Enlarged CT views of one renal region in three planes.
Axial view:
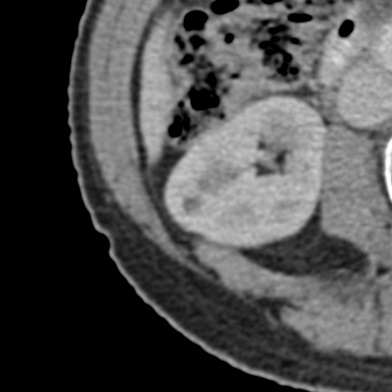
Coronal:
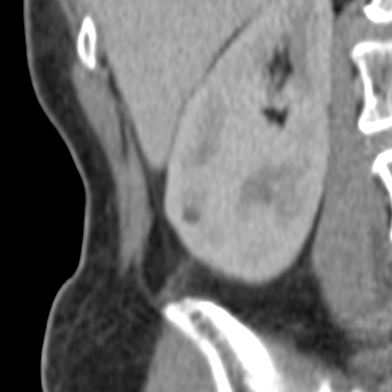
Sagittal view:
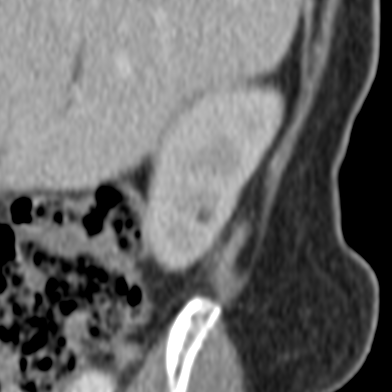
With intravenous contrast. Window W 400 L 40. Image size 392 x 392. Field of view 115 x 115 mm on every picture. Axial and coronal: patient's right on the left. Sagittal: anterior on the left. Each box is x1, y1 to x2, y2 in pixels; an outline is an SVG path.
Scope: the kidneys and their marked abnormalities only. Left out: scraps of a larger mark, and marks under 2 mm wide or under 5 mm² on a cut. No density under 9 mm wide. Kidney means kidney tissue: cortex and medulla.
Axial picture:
Right kidney tissue: outline M270 97H296L302 100L312 107L322 123V190L307 223L279 241L261 246H252L248 249L229 244H220L181 228L168 210V181L181 155L214 125L230 119L245 107Z.
[{"finding": "focal abnormality", "kidney": "right", "site": "lateral part", "size": "6 x 5 mm", "location": "x1=181 y1=194 x2=203 y2=215"}]
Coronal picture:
Right kidney tissue: outline M275 0H330L333 18L329 110L330 153L327 161L325 189L311 225L306 246L298 260L286 271L275 276L269 282L259 283L225 276L198 260L179 240V234L168 218L165 205V188L168 181L170 157L187 103L229 46Z.
[{"finding": "focal abnormality", "kidney": "right", "site": "lateral lower pole", "size": "6 x 5 mm", "location": "x1=181 y1=204 x2=202 y2=228"}]
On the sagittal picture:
Right kidney tissue: outline M241 83L269 85L278 92L283 104V114L278 131L261 163L243 187L232 215L219 235V240L185 268L167 271L153 260L142 230L143 217L147 209L150 188L155 174L156 160L166 131L190 105L209 94Z.
[{"finding": "focal abnormality", "kidney": "right", "site": "lower pole", "size": "6 x 5 mm", "location": "x1=194 y1=204 x2=214 y2=228"}]
Axial x1=181 y1=194 x2=203 y2=215, coronal x1=181 y1=204 x2=202 y2=228 and sagittal x1=194 y1=204 x2=214 y2=228 show the same focal abnormality: right kidney, lateral lower pole, 5 mm wide, 5 mm deep and 6 mm tall on these cuts.